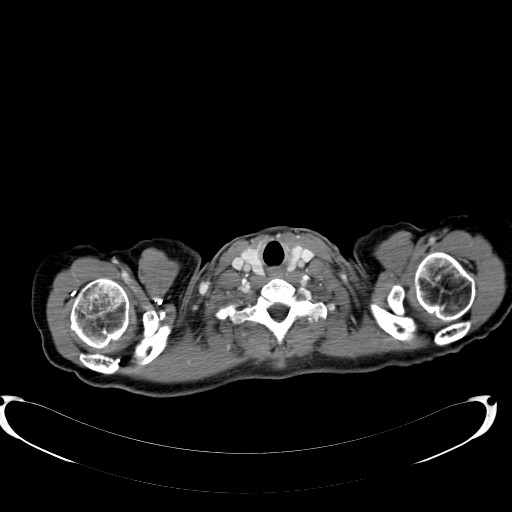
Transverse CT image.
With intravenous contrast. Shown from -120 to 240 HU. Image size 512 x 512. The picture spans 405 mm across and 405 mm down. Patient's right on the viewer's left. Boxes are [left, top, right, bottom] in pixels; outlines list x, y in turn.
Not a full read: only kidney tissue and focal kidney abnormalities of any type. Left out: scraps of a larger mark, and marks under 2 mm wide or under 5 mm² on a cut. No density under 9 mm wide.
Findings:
This slice is roughly 27 cm above the level of the kidney and shows no kidney.